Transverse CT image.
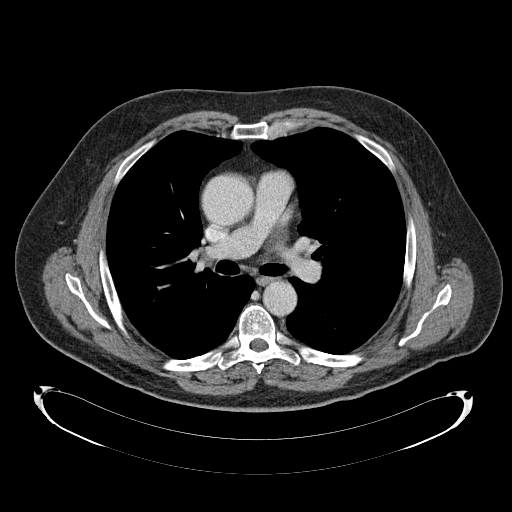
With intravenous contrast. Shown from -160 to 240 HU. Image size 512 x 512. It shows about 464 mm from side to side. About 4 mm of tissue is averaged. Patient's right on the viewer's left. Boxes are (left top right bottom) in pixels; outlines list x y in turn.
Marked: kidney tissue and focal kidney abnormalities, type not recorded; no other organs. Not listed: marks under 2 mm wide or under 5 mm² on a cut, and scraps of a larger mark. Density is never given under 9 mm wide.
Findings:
The slice lies above the level of the kidneys, by roughly 16 cm; no kidney tissue is cut.